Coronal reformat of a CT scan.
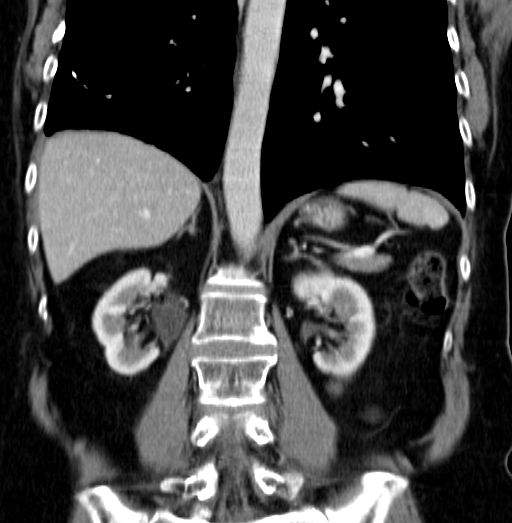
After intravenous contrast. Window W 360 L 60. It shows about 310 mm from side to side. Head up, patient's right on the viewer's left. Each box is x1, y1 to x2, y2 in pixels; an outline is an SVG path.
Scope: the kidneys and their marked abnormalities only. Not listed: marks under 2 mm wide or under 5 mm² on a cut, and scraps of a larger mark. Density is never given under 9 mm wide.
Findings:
Right kidney tissue: x1=91 y1=268 x2=160 y2=378. Left kidney x1=294 y1=271 x2=376 y2=376.
No focal abnormality is marked in either kidney on this image.